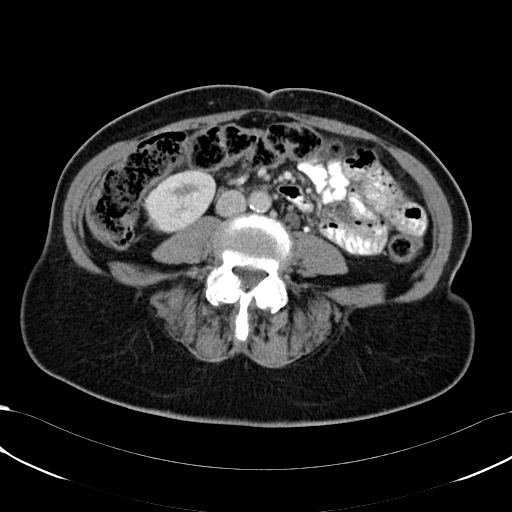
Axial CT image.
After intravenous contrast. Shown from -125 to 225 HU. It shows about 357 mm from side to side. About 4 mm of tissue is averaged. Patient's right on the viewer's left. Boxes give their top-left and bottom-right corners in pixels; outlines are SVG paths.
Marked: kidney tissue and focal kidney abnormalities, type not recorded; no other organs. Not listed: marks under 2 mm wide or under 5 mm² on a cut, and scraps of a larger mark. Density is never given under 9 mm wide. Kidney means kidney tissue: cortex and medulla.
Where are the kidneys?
Right kidney tissue: x1=146 y1=169 x2=217 y2=233, at the level of its lower pole. The left kidney ends at about this level.
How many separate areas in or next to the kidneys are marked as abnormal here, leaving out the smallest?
None to list on this cut.